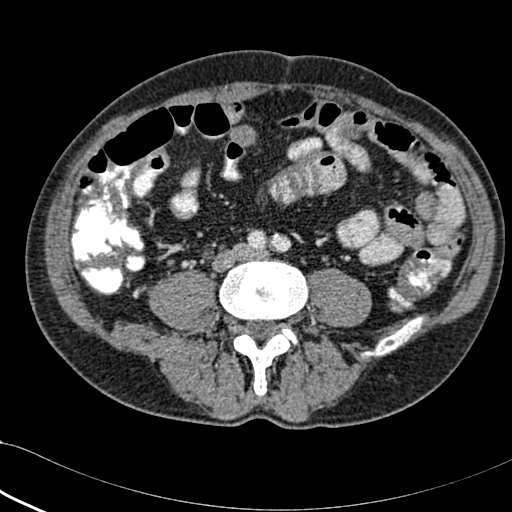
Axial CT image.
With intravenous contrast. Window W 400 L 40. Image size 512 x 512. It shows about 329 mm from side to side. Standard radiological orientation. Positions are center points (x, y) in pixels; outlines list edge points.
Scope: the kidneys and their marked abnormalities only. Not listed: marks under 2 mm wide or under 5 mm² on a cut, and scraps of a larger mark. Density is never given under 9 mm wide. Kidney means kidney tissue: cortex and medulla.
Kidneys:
This slice is about 3 cm below the level of the kidney and shows no kidney.